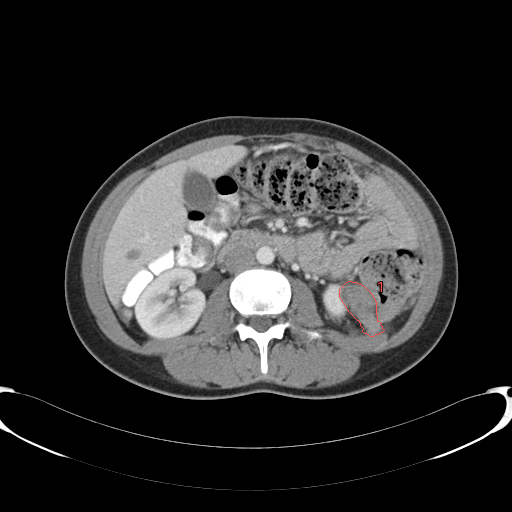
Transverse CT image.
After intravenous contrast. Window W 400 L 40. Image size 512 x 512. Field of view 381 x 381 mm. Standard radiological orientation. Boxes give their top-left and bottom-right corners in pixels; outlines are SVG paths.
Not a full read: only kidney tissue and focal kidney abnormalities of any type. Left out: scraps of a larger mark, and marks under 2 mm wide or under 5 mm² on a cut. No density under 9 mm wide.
Right kidney tissue: x1=133 y1=266 x2=207 y2=339. Left kidney x1=321 y1=281 x2=348 y2=323.
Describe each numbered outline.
1. Focal lesion of the left kidney, 44 x 21 mm, attenuation near 55 HU, hypodense to the adjacent parenchyma (145 HU).